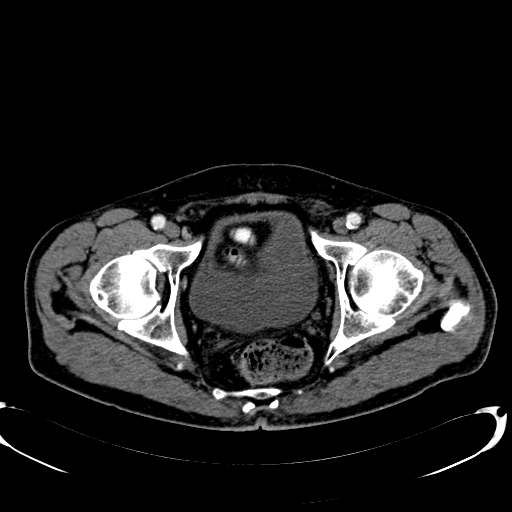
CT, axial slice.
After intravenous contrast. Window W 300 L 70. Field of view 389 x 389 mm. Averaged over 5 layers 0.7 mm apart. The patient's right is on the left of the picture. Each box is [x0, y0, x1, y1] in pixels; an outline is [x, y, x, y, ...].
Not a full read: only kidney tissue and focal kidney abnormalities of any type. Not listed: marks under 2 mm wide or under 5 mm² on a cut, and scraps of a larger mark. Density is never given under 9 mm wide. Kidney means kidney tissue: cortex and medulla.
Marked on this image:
This slice is roughly 17 cm below the level of the kidney and shows no kidney.